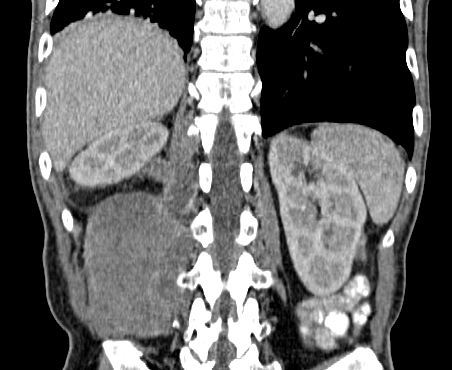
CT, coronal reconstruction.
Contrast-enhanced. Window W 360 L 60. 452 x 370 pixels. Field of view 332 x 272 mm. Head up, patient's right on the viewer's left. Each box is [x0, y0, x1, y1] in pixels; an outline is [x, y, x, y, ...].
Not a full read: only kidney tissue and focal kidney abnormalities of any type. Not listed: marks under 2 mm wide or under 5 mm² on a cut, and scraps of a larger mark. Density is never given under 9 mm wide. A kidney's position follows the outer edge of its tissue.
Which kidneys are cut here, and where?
Right kidney tissue: [65, 119, 170, 190]. Left kidney tissue: [267, 133, 369, 298].
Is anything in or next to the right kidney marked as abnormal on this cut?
No. The right kidney shows no marked lesion here.
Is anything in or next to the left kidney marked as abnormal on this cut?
No. The left kidney shows no marked lesion here.